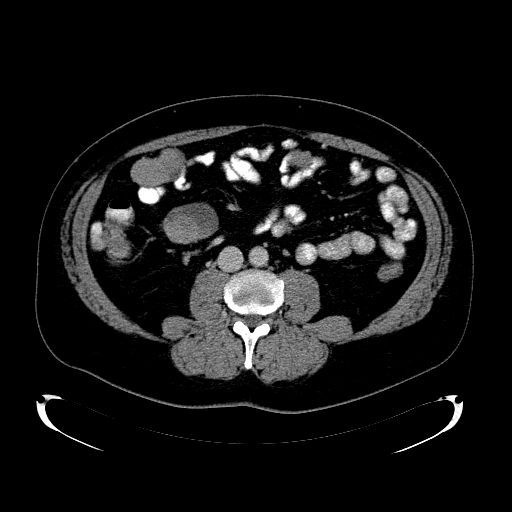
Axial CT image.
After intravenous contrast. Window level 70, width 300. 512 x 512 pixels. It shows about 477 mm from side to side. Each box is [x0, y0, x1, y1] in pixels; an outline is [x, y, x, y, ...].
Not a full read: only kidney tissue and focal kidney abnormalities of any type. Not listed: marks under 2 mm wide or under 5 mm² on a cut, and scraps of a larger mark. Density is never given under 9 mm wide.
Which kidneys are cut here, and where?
The slice lies below the level of the kidneys, by less than 3 cm; no kidney tissue is cut.
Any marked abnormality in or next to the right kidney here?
No.
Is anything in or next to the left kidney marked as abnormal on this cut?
No.